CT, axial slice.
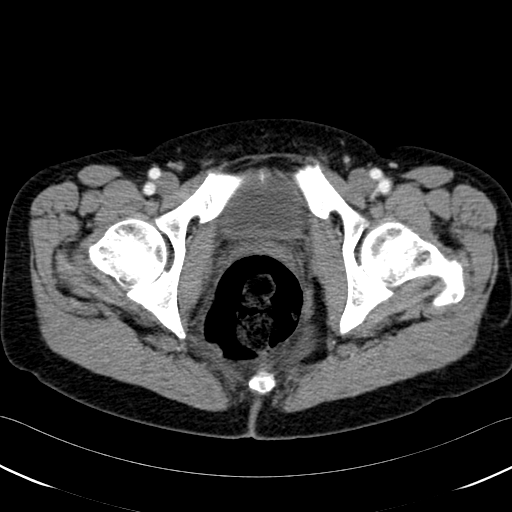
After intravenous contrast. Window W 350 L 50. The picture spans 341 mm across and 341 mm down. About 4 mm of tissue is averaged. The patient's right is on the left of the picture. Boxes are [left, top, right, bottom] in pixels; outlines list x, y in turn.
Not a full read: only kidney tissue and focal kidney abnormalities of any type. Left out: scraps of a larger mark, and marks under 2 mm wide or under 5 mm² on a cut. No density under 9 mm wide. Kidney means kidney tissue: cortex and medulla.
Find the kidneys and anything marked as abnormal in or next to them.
The slice lies below the level of the kidneys, by roughly 19 cm; no kidney tissue is cut.